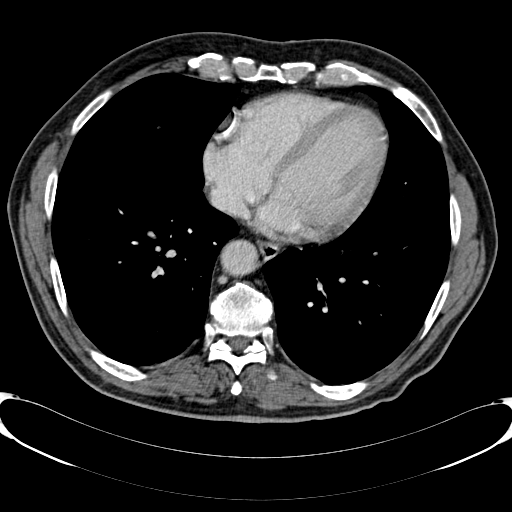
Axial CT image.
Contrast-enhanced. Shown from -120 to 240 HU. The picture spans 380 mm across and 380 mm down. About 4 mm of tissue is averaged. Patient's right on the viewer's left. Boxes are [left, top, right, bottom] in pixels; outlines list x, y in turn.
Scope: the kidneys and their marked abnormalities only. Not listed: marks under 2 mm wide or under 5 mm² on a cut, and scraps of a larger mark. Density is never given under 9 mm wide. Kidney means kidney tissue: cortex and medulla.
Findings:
No kidney is on this slice, which lies roughly 9 cm above the level of the kidneys.